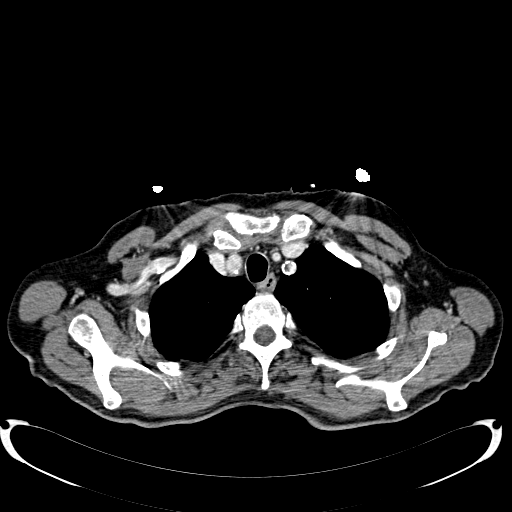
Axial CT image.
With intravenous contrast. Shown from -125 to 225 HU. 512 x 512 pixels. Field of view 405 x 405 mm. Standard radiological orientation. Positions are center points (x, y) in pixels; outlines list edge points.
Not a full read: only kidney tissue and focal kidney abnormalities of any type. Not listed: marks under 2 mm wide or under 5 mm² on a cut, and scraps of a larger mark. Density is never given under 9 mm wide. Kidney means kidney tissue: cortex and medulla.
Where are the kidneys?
No kidney is on this slice, which lies about 26 cm above the level of the kidney.
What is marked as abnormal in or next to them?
None.